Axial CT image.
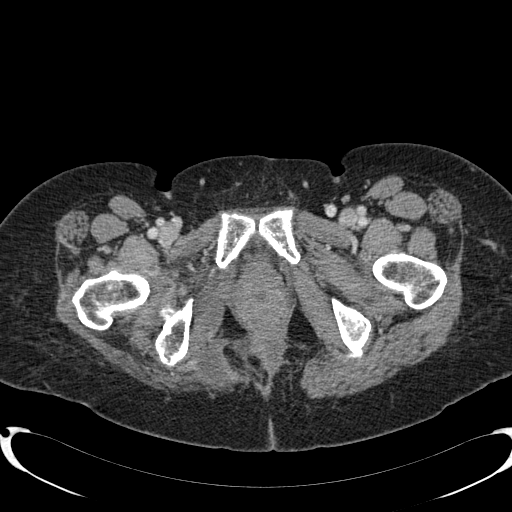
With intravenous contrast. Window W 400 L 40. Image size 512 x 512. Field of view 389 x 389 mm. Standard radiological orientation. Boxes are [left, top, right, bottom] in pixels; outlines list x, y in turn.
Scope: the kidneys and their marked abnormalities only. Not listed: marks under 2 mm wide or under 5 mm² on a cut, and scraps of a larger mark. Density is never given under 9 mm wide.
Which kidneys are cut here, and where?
No kidney is on this slice, which lies about 21 cm below the level of the kidneys.
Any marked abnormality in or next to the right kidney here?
No.
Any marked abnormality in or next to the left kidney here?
No.